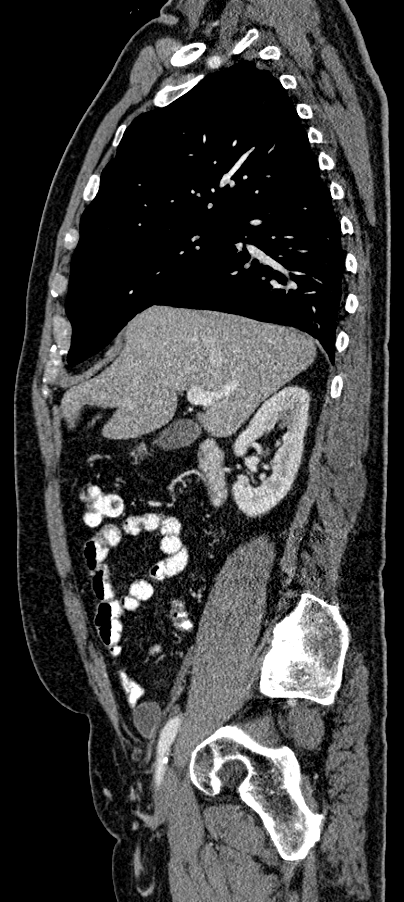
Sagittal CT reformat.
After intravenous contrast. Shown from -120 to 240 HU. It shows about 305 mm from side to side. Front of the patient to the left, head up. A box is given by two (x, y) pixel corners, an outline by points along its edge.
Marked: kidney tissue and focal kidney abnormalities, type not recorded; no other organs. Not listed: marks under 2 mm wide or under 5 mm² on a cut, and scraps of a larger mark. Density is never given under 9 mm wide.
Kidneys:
Right kidney tissue: outline (291, 386) (298, 386) (303, 388) (311, 396) (308, 405) (308, 411) (310, 415) (305, 434) (305, 443) (296, 477) (287, 495) (277, 505) (257, 517) (248, 515) (244, 513) (240, 509) (240, 506) (237, 504) (232, 491) (234, 483) (239, 480) (245, 480) (244, 485) (248, 488) (257, 488) (263, 485) (264, 480) (272, 473) (272, 460) (283, 444) (282, 437) (287, 430) (281, 422) (281, 418) (278, 416) (272, 420) (262, 436) (250, 442) (247, 451) (242, 457) (236, 456) (234, 451) (235, 444) (255, 413) (261, 408) (266, 401) (278, 392).
The right kidney shows no marked lesion here.